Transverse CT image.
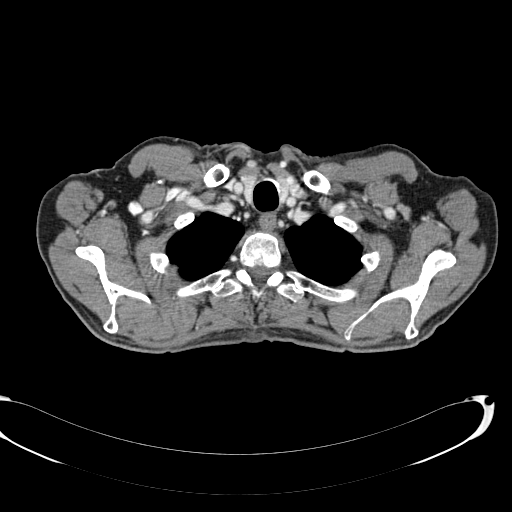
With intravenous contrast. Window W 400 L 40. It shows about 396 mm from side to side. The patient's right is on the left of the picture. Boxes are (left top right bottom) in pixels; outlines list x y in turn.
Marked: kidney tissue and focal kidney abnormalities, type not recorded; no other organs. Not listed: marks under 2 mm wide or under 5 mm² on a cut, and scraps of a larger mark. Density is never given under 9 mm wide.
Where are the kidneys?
The slice lies above the level of the kidney, by roughly 25 cm; no kidney tissue is cut.
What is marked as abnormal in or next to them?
None.